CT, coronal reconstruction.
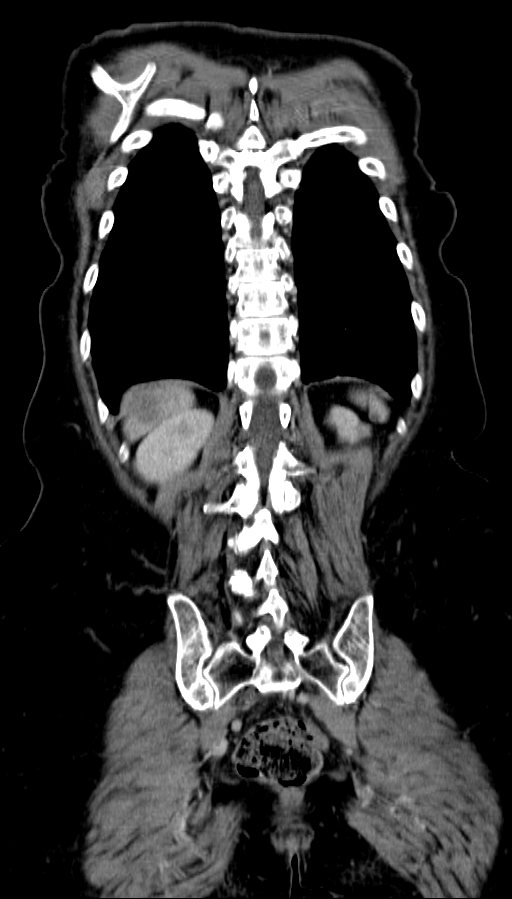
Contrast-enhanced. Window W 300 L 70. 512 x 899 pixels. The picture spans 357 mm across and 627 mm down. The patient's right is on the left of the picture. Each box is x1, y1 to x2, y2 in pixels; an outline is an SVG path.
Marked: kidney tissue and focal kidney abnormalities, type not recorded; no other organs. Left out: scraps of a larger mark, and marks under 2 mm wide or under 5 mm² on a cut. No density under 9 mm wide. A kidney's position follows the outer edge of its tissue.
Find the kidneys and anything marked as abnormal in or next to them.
Right kidney tissue: x1=134 y1=407 x2=215 y2=484. Left kidney tissue: x1=327 y1=405 x2=370 y2=444.
No focal abnormality is recorded in either kidney on this cut.